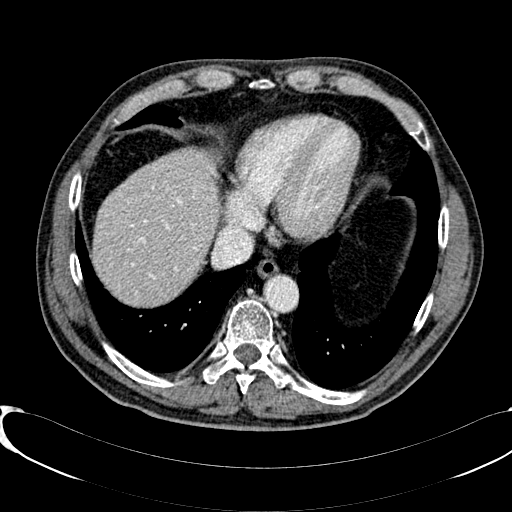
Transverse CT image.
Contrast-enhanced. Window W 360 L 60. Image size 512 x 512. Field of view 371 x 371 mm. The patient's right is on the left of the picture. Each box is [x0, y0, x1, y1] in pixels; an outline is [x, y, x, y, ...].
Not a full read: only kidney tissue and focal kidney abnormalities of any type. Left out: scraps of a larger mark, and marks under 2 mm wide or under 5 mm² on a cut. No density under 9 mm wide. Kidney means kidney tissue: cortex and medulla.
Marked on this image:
The slice lies above the level of the kidneys, by roughly 7 cm; no kidney tissue is cut.